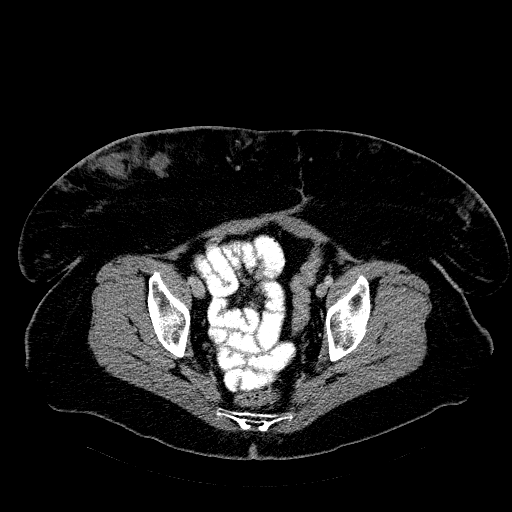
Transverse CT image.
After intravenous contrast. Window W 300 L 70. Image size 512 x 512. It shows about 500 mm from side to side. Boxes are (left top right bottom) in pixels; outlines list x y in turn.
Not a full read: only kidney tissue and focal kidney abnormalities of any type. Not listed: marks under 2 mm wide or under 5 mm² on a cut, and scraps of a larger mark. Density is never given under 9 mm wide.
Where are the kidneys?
No kidney is on this slice, which lies about 17 cm below the level of the kidneys.
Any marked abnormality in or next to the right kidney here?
No.
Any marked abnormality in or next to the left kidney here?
No.